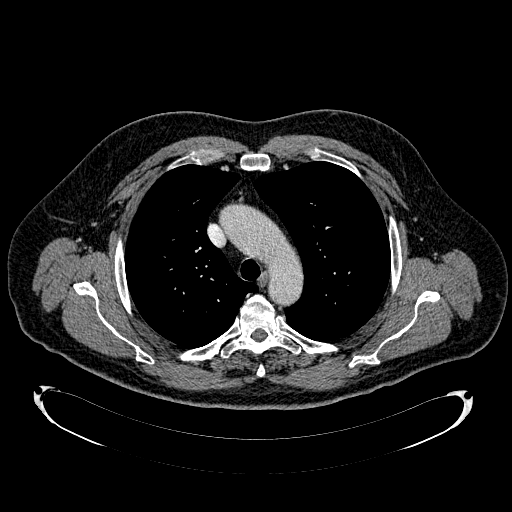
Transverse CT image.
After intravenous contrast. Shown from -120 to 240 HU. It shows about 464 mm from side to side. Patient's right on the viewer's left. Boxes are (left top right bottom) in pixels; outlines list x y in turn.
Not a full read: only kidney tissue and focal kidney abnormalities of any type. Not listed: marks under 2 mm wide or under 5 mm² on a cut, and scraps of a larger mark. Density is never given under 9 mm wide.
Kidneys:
The slice lies above the level of the kidneys, by roughly 21 cm; no kidney tissue is cut.